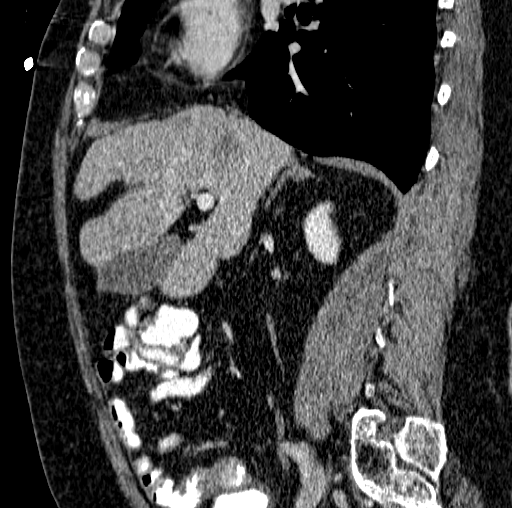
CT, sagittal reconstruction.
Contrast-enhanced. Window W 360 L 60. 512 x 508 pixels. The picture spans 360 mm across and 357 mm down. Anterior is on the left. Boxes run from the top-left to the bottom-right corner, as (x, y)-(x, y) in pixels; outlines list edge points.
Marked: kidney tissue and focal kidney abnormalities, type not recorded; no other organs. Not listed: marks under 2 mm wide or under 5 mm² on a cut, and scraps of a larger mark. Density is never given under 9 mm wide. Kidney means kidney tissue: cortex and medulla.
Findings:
Right kidney tissue: outline (324, 201) (331, 201) (334, 205) (336, 210) (334, 216) (336, 218) (338, 231) (340, 233) (340, 251) (338, 253) (338, 260) (334, 265) (326, 265) (317, 260) (310, 252) (309, 247) (307, 245) (306, 236) (304, 234) (304, 222) (310, 211).
The right kidney shows no marked focal lesion here.